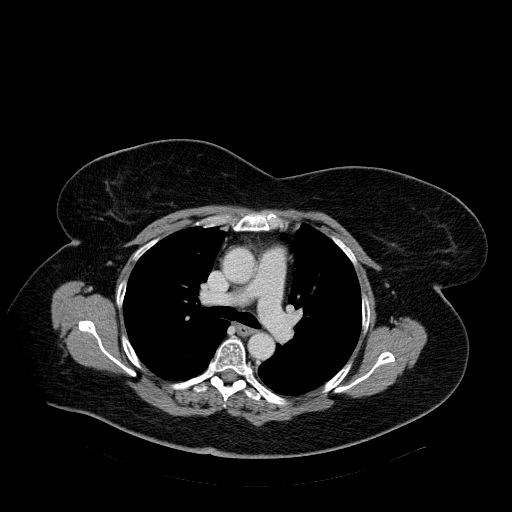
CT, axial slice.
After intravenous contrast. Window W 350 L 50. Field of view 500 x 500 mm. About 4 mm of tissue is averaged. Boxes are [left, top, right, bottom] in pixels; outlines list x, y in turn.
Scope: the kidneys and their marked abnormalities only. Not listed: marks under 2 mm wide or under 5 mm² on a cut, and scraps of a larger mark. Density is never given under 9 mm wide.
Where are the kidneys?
No kidney is on this slice, which lies roughly 16 cm above the level of the kidneys.
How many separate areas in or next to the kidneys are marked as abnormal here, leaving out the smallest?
None.